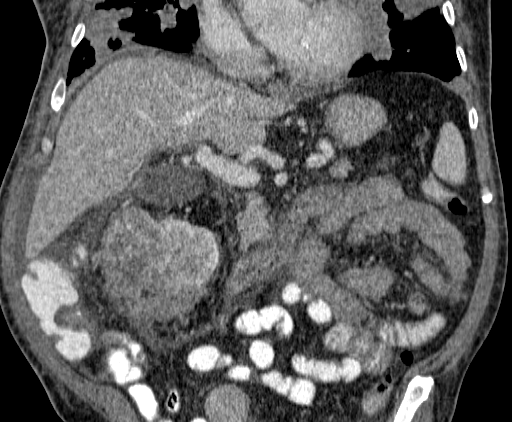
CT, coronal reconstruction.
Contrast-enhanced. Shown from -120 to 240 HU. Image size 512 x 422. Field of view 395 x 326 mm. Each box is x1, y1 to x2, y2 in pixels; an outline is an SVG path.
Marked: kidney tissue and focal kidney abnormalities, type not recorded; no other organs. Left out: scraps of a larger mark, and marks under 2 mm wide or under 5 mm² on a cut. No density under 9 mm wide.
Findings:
Right kidney tissue: outline M152 216L157 218H181L190 224L206 228L216 238L220 261L209 255L207 251H178L176 249H169L165 247L167 243H171L174 240V237L171 234H165L164 231L160 228V226L154 223Z. No left kidney on this image.
The right kidney has a focal lesion of 106 by 89 mm, outline M123 208H140L150 214L155 220L154 222L160 224L161 228L164 230L165 233H171L174 236V241L173 243L165 245V247H169L171 249H178L180 251H209L211 255L218 259V264L212 273L213 278L206 281V282L211 289L207 292L209 294H214L211 295L206 299L201 300L199 305H196L192 311H187L185 313L190 324L189 325H175L173 323H155L152 326L153 328L151 329H140L138 327H131V322L127 317L117 315L116 313H114L120 308L121 303L126 302L122 301L123 299L120 297L108 296L104 293L105 282L103 278L105 276L101 271L105 270L101 268L103 265L100 262V257L102 254L101 249L103 246L100 243L103 241V231L108 228L105 227V224L101 222H104L109 217L110 212L114 210H121Z; about 55 HU inside, hypodense to the adjacent parenchyma (90 HU).